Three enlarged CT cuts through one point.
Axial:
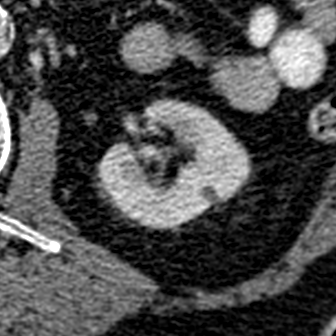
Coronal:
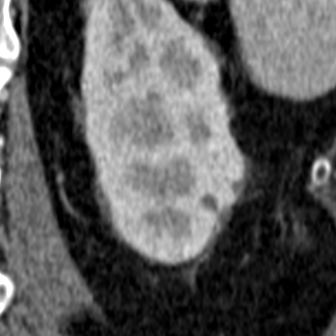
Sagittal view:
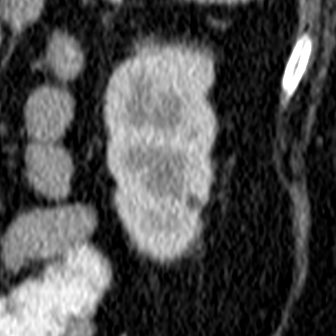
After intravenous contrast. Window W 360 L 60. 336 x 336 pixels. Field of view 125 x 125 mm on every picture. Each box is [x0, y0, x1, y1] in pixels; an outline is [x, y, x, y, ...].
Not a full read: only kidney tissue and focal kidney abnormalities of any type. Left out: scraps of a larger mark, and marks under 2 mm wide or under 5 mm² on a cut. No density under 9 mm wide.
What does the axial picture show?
Left kidney tissue: outline [157, 100, 175, 100, 194, 107, 200, 107, 202, 111, 213, 116, 224, 129, 229, 129, 231, 131, 232, 137, 240, 143, 247, 154, 247, 160, 251, 163, 251, 175, 247, 177, 245, 183, 238, 190, 238, 192, 233, 193, 227, 200, 218, 201, 218, 194, 213, 189, 205, 186, 201, 190, 201, 194, 206, 199, 216, 200, 214, 207, 208, 209, 202, 215, 194, 217, 190, 222, 186, 222, 180, 226, 146, 226, 140, 222, 136, 222, 132, 217, 124, 215, 117, 208, 117, 206, 110, 201, 103, 188, 99, 186, 99, 177, 97, 175, 99, 163, 103, 161, 108, 149, 115, 146, 117, 142, 123, 140, 130, 143, 136, 153, 137, 161, 141, 163, 145, 171, 149, 175, 160, 178, 162, 184, 170, 184, 172, 180, 178, 176, 181, 171, 181, 167, 192, 158, 192, 153, 188, 149, 182, 147, 176, 137, 172, 135, 168, 129, 161, 129, 160, 127, 158, 131, 148, 131, 146, 129, 143, 121, 143, 114, 146, 107, 148, 105, 152, 105].
| Finding and side | Description | Size on this cut | Attenuation | Position |
|---|---|---|---|---|
| focal lesion, left kidney | posterolateral part | 0.7 x 0.5 cm | - | [199, 184, 220, 202] |
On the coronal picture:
Left kidney tissue: outline [90, 0, 165, 0, 172, 9, 178, 13, 179, 18, 191, 27, 195, 28, 201, 34, 205, 42, 216, 53, 220, 71, 220, 90, 223, 100, 228, 107, 229, 123, 234, 143, 238, 146, 245, 163, 245, 175, 243, 180, 234, 181, 230, 184, 230, 188, 232, 191, 239, 195, 238, 201, 232, 205, 228, 212, 220, 220, 219, 228, 214, 240, 208, 244, 207, 249, 203, 253, 176, 266, 163, 266, 151, 258, 143, 257, 137, 250, 133, 249, 128, 242, 123, 240, 110, 216, 105, 196, 99, 188, 94, 159, 90, 145, 85, 136, 83, 70, 85, 58, 86, 13, 89, 8].
| Finding and side | Description | Size on this cut | Attenuation | Position |
|---|---|---|---|---|
| focal lesion, left kidney | lateral lower third | 0.8 x 0.6 cm | - | [199, 191, 220, 215] |
| focal lesion, left kidney | lateral lower third | 0.6 x 0.4 cm | - | [228, 179, 247, 195] |
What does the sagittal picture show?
Left kidney tissue: outline [143, 47, 195, 47, 201, 51, 208, 52, 213, 60, 213, 84, 209, 95, 209, 102, 215, 117, 216, 131, 211, 155, 213, 162, 211, 197, 208, 205, 202, 210, 198, 240, 192, 244, 186, 254, 171, 263, 161, 263, 156, 259, 152, 259, 144, 255, 131, 241, 123, 221, 118, 216, 116, 210, 116, 183, 111, 169, 107, 164, 107, 130, 104, 113, 107, 86, 111, 82, 116, 69, 125, 61, 132, 59].
| Finding and side | Description | Size on this cut | Attenuation | Position |
|---|---|---|---|---|
| focal lesion, left kidney | posterior lower third | 0.7 x 0.5 cm | - | [184, 191, 203, 215] |
The focal lesion at [199, 184, 220, 202] (axial), [199, 191, 220, 215] (coronal) and [184, 191, 203, 215] (sagittal) is one and the same: left kidney, posterolateral lower third, transverse 6 mm, AP 6 mm, craniocaudal 7 mm.